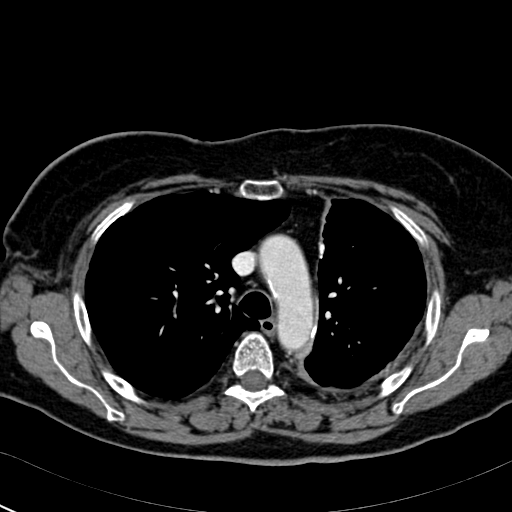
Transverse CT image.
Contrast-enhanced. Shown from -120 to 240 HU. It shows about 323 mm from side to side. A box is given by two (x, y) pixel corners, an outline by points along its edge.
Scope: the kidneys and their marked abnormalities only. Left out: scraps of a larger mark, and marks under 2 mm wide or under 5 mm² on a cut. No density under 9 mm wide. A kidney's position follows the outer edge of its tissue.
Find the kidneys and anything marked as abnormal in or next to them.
No kidney is on this slice, which lies about 18 cm above the level of the kidneys.